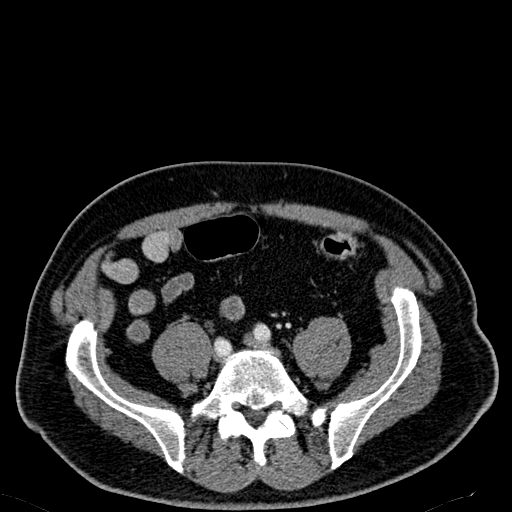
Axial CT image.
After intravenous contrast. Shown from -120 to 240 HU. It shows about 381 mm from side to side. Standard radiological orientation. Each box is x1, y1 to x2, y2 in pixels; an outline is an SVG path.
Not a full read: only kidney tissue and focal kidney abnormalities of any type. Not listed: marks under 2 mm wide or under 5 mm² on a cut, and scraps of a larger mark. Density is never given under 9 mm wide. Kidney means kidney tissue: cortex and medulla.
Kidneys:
No kidney is on this slice, which lies about 8 cm below the level of the kidneys.